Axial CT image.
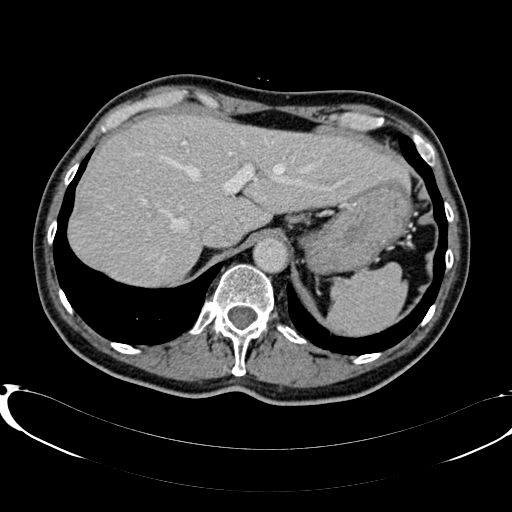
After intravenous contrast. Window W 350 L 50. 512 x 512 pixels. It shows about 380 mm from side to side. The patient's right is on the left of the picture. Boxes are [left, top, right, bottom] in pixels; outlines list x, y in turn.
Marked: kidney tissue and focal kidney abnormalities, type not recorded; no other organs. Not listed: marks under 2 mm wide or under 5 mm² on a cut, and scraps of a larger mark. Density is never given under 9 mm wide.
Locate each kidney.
The slice lies above the level of the kidney, by roughly 6 cm; no kidney tissue is cut.
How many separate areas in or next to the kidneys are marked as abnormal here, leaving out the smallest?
None.